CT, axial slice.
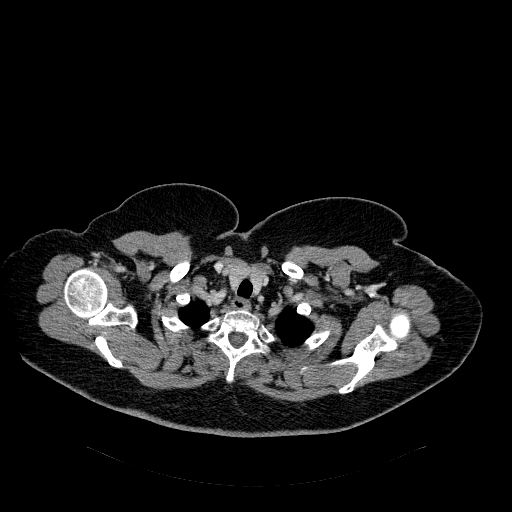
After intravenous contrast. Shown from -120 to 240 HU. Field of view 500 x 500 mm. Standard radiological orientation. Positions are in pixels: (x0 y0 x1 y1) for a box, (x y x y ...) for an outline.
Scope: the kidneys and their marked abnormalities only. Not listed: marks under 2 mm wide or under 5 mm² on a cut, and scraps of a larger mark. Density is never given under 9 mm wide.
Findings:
This slice is roughly 24 cm above the level of the kidneys and shows no kidney.